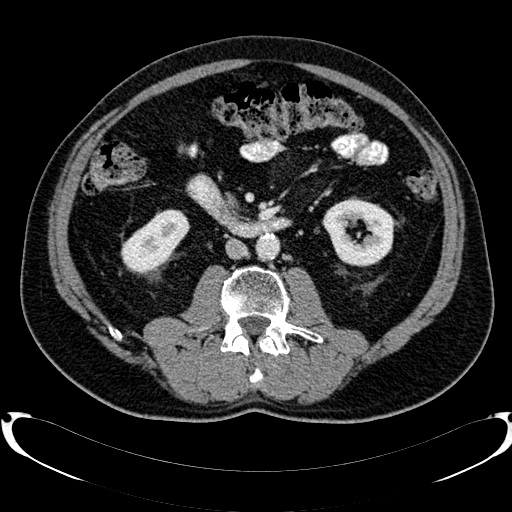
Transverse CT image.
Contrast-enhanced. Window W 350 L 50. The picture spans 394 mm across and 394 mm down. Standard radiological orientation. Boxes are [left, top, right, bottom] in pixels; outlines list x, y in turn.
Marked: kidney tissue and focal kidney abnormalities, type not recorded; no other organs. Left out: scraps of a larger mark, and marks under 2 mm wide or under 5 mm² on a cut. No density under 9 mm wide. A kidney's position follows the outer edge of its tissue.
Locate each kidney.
The right renal parenchyma is at [119, 208, 191, 275], at the level of its lower third. Left kidney [322, 198, 395, 267]; the slice crosses its lower third.
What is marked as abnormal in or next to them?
No focal abnormality is marked in either kidney on this image.